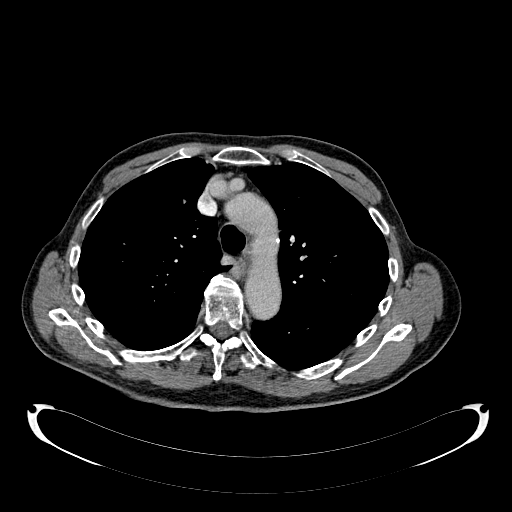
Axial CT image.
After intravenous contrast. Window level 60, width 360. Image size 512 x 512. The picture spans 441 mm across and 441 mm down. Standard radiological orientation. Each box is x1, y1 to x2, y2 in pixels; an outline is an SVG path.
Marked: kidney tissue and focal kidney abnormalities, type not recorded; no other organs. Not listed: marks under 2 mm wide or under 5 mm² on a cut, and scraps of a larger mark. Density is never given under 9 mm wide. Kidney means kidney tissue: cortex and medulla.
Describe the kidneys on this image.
The slice lies above the level of the kidneys, by roughly 18 cm; no kidney tissue is cut.